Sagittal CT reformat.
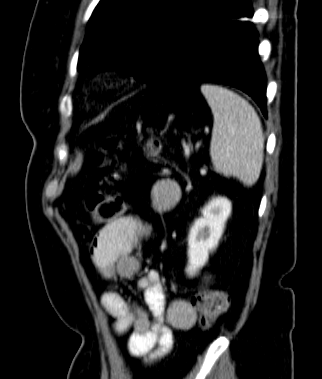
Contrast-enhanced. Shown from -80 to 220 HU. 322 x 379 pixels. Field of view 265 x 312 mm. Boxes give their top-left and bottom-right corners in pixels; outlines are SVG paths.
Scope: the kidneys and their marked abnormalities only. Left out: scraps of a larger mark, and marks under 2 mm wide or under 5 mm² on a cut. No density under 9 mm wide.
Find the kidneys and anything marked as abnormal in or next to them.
Left kidney tissue: x1=185 y1=195 x2=234 y2=275.
The left kidney shows no marked focal abnormality here.